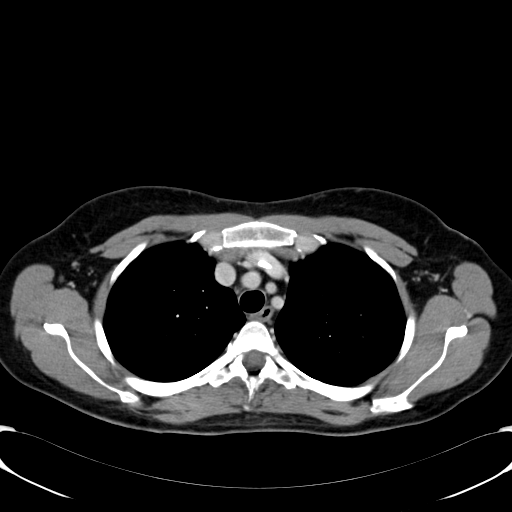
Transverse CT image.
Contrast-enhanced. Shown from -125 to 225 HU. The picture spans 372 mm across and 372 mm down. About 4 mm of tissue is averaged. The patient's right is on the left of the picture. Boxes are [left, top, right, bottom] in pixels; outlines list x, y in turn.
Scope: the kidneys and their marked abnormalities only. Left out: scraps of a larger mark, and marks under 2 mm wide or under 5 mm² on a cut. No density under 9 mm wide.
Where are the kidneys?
No kidney is on this slice, which lies about 17 cm above the level of the kidneys.
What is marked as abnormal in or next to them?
None.